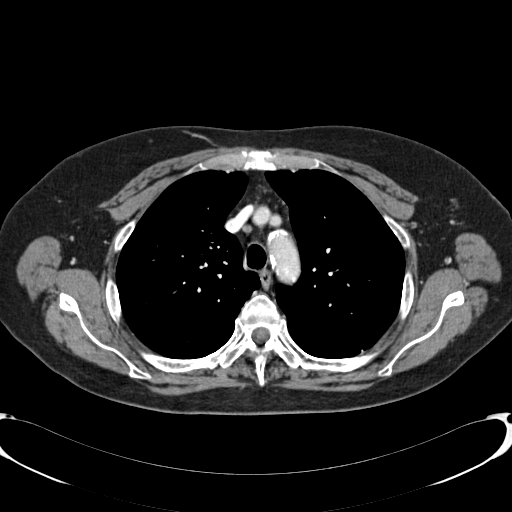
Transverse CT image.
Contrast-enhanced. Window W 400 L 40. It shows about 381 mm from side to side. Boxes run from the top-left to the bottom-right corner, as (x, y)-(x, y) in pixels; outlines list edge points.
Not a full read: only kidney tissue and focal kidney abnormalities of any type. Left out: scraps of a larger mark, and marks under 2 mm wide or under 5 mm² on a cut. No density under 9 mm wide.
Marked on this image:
This slice is roughly 20 cm above the level of the kidney and shows no kidney.